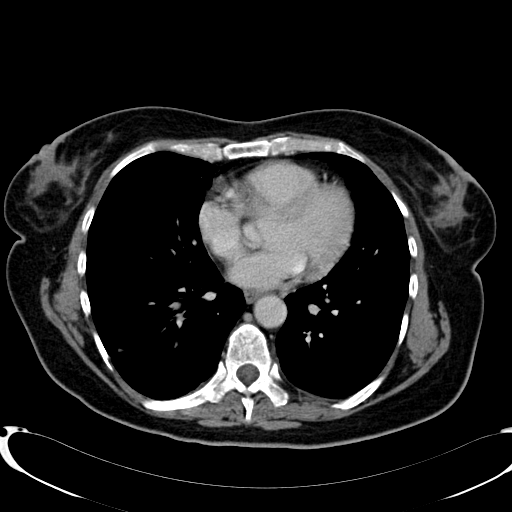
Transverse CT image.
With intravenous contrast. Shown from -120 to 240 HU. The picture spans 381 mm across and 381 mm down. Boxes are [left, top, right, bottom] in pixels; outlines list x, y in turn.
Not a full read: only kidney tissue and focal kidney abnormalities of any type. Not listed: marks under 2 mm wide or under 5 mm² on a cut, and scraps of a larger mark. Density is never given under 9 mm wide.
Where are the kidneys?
The slice lies above the level of the kidneys, by roughly 10 cm; no kidney tissue is cut.
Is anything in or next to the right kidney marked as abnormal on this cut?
No.
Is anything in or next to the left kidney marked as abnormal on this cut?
No.